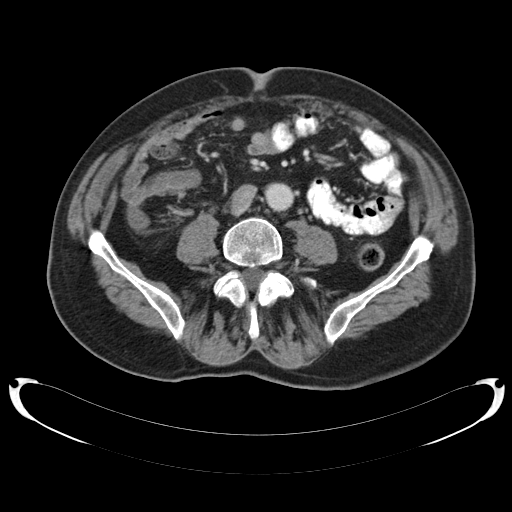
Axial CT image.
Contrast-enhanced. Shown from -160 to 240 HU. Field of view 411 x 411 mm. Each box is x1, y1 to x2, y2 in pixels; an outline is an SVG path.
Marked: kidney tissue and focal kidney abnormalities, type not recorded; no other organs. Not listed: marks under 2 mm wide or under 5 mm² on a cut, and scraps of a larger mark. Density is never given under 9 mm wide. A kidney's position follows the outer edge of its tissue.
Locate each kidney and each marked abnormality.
The slice lies below the level of the kidneys, by less than 3 cm; no kidney tissue is cut.